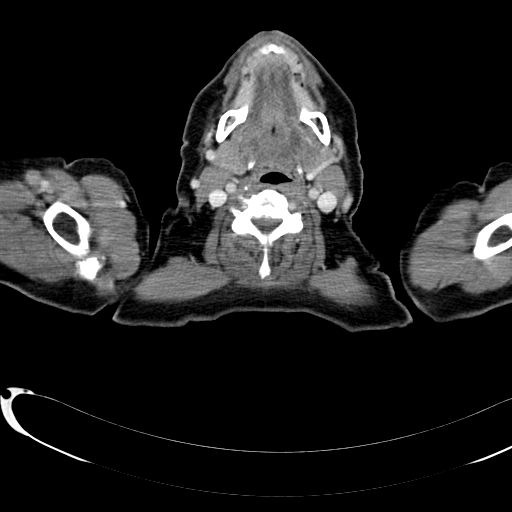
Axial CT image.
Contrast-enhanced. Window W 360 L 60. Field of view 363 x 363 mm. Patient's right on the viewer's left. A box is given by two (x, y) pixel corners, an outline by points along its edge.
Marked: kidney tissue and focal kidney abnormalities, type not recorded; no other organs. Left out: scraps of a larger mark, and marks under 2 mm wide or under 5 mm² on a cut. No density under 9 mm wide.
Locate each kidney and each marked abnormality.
This slice is about 30 cm above the level of the kidneys and shows no kidney.